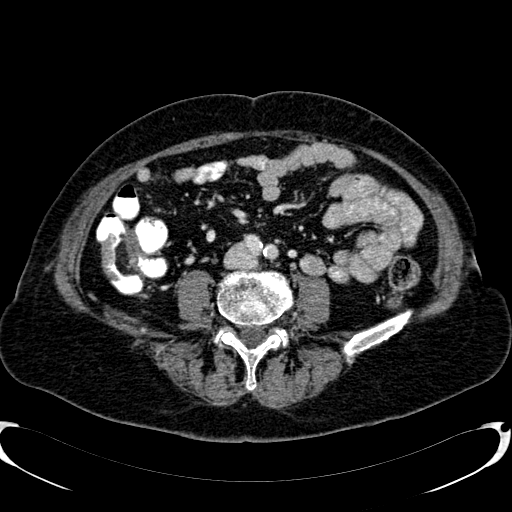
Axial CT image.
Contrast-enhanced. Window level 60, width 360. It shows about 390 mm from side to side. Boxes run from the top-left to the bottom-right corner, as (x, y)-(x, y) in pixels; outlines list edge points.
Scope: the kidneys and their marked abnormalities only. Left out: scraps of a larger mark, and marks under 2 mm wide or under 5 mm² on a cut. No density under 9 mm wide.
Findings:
No kidney is on this slice, which lies less than 3 cm below the level of the kidney.